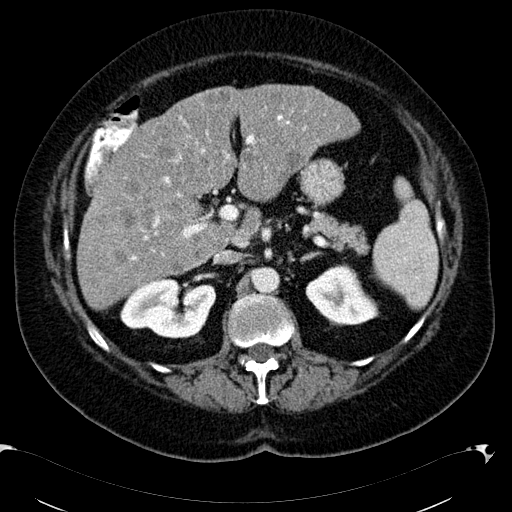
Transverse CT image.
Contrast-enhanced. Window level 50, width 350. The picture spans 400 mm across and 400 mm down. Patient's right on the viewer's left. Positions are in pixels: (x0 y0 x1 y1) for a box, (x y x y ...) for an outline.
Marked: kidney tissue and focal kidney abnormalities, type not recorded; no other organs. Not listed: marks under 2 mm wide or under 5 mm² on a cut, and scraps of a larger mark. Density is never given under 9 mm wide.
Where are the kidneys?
Right kidney tissue: outline (162 280 173 280 178 285 178 303 177 306 175 306 172 309 172 311 176 316 183 315 186 313 188 307 186 305 186 296 189 292 199 287 200 285 210 285 211 287 213 287 212 288 214 289 216 294 216 300 212 304 209 315 207 316 205 324 202 326 200 332 195 335 192 335 191 337 172 338 156 334 153 330 147 328 133 329 124 323 123 319 121 318 121 313 124 309 124 306 127 304 129 298 138 289 144 287 145 285 152 283 160 283 161 283 159 281), cut through its middle third. Left kidney tissue: outline (335 268 347 268 355 274 358 286 360 287 362 293 375 306 376 315 372 319 362 324 337 324 321 314 308 298 306 294 306 288 308 284 318 279 326 271), at the level of its upper third.
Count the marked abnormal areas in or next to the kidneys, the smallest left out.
None.
No focal abnormality is marked in either kidney on this image.